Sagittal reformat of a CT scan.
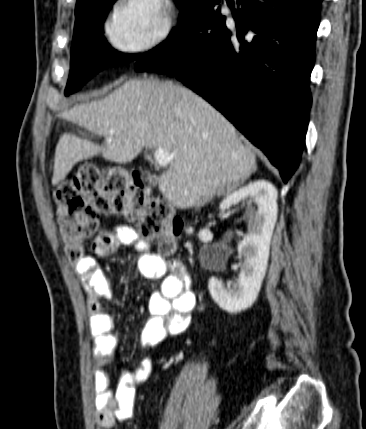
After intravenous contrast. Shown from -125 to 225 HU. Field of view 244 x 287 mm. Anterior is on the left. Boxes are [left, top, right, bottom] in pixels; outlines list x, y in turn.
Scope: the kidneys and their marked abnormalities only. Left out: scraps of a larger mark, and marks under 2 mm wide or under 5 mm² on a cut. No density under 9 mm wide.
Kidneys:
Right kidney [208, 178, 281, 316].
No focal abnormality is recorded in the right kidney on this cut.